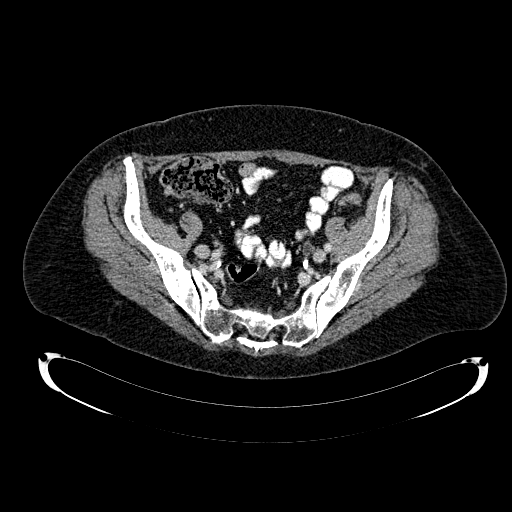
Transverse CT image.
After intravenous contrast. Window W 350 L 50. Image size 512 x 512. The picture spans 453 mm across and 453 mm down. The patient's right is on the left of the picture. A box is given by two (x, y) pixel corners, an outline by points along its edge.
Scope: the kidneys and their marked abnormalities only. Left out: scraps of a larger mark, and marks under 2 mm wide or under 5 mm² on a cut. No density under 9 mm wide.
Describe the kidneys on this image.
The slice lies below the level of the kidneys, by roughly 8 cm; no kidney tissue is cut.